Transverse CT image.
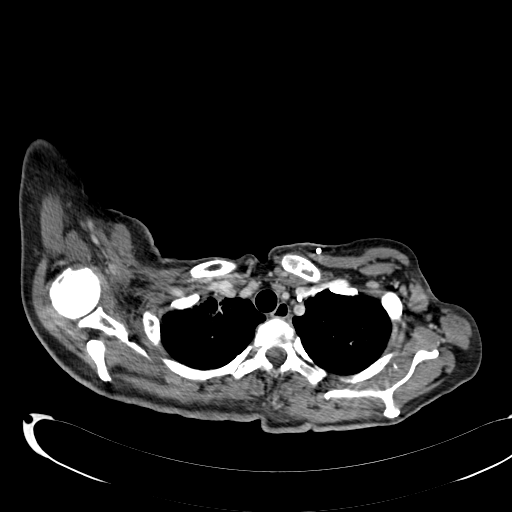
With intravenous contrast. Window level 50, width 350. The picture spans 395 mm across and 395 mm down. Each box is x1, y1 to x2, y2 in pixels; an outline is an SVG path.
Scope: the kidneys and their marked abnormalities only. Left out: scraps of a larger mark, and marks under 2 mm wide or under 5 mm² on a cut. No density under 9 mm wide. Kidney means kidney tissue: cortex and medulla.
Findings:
No kidney is on this slice, which lies about 19 cm above the level of the kidneys.